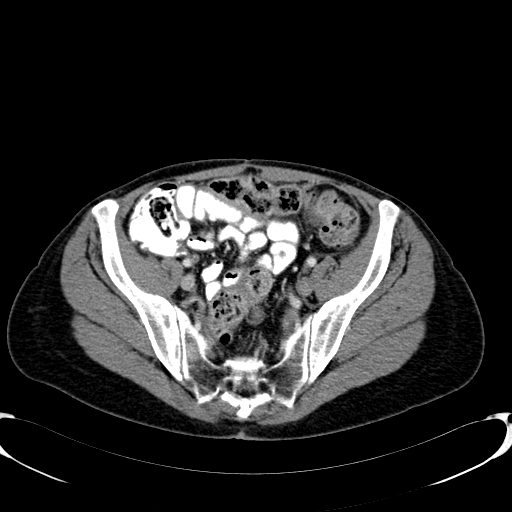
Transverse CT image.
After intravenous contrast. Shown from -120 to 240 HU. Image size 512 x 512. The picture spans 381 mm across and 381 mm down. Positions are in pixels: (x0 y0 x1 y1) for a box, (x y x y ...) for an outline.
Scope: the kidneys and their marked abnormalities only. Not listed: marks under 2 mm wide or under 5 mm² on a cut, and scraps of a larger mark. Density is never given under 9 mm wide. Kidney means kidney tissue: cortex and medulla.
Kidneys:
The slice lies below the level of the kidneys, by roughly 11 cm; no kidney tissue is cut.